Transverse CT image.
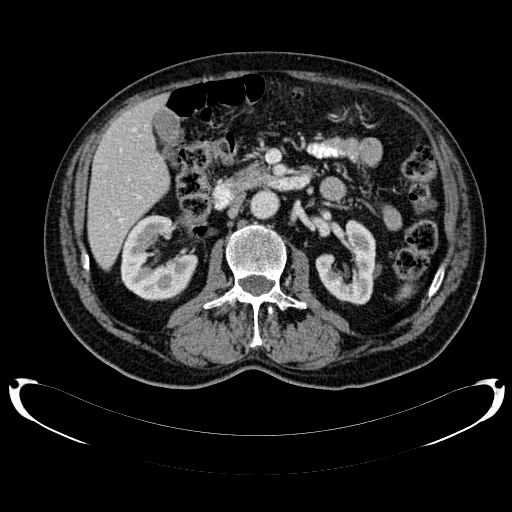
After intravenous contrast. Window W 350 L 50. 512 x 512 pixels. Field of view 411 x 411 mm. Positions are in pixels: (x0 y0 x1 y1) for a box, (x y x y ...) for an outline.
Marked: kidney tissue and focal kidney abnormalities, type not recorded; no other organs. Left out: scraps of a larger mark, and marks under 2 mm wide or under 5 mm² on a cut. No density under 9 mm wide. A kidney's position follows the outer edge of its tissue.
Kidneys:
The right renal parenchyma is at (119 213 200 302). Left kidney (314 218 378 306), at the level of its middle third.
No lesion is recorded in either kidney on this cut.